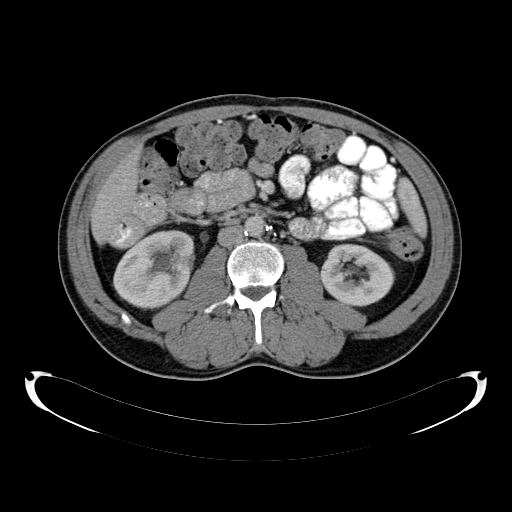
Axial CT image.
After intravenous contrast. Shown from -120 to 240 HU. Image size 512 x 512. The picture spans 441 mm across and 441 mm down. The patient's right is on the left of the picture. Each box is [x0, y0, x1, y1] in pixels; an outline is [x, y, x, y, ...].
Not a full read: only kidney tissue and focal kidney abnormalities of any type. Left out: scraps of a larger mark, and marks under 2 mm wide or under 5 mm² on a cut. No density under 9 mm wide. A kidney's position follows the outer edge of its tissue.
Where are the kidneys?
Right kidney tissue: [111, 229, 196, 310]. Left kidney tissue: [320, 242, 396, 309].
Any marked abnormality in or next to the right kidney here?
None to list on this cut.
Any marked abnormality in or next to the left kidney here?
No. No focal abnormality is marked in the left kidney on this image.